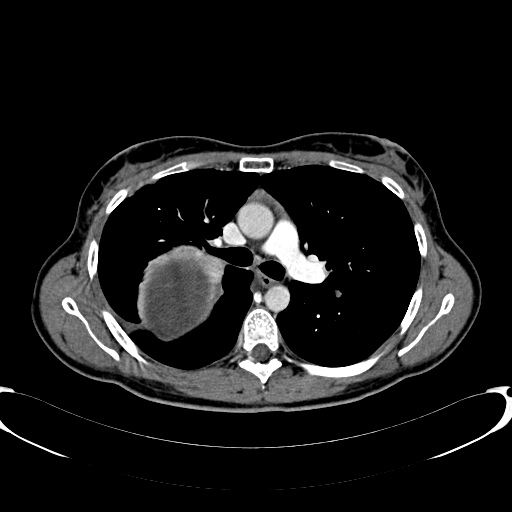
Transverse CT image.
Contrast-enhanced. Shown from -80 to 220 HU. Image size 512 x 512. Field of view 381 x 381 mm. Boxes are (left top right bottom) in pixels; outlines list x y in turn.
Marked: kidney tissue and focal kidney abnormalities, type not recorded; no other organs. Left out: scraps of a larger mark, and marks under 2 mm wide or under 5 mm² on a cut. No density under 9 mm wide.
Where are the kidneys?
This slice is about 15 cm above the level of the kidneys and shows no kidney.
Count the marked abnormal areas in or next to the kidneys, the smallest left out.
None.